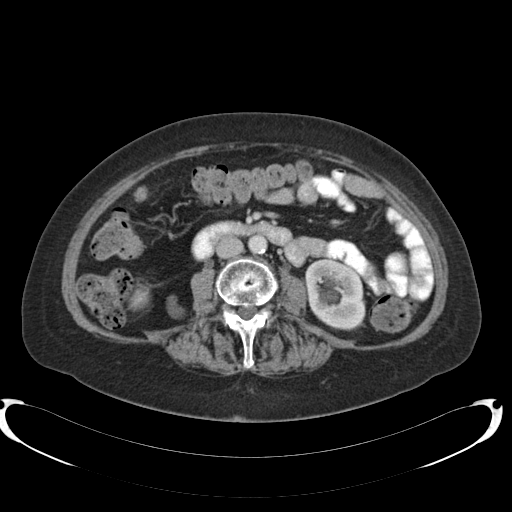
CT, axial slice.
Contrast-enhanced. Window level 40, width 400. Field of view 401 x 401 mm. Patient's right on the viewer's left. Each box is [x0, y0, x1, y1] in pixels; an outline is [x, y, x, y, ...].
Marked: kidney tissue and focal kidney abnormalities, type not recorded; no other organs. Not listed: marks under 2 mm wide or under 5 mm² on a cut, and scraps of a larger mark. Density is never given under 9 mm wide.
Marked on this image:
The right renal parenchyma is at [128, 285, 150, 311]; the slice crosses its lower third. Left kidney [303, 257, 367, 331], cut through its lower third.
No lesion is recorded in either kidney on this cut.